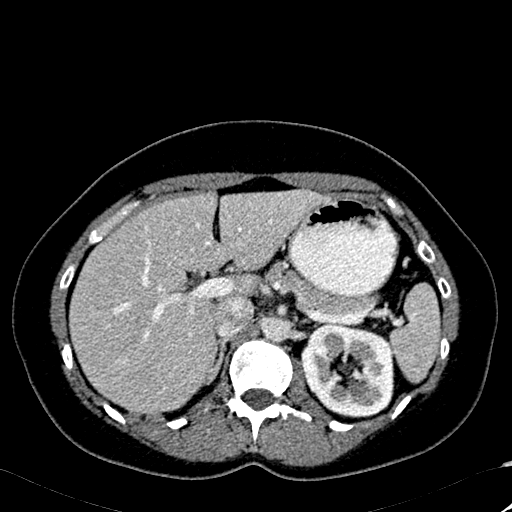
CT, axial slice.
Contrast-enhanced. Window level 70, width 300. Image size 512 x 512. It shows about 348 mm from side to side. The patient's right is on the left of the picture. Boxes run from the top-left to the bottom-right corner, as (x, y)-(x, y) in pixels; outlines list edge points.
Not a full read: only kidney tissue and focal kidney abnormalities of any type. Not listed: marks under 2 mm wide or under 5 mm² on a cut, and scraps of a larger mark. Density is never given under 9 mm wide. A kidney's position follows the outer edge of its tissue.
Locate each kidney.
The right kidney is not seen on this cut. Left kidney tissue: (300, 324)-(395, 418).
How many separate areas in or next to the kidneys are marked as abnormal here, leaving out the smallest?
None.
No focal abnormality is marked in the left kidney on this image.